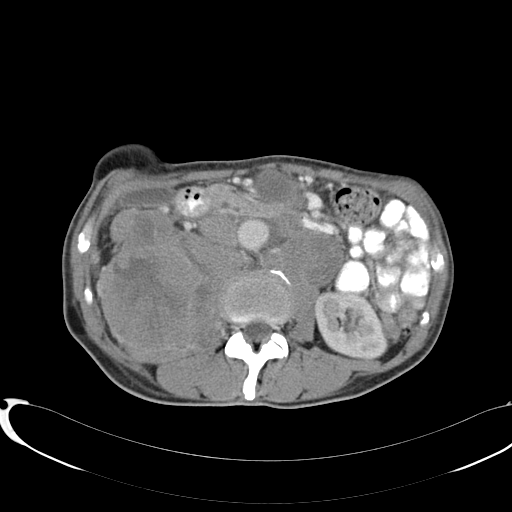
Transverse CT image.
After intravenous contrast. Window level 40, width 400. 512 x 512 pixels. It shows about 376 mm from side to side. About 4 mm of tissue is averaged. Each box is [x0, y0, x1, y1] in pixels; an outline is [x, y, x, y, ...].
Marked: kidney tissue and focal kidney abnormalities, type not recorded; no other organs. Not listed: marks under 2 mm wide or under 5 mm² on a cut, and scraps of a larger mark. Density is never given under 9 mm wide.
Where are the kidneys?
The right kidney is not seen on this cut. Left kidney tissue: [313, 291, 390, 361]; the slice crosses its lower third.
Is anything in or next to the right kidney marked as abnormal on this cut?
No.
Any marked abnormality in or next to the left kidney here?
No. No focal abnormality is recorded in the left kidney on this cut.